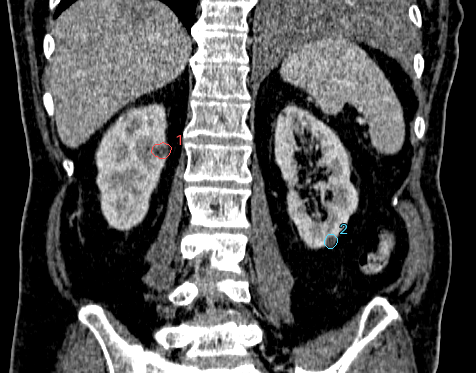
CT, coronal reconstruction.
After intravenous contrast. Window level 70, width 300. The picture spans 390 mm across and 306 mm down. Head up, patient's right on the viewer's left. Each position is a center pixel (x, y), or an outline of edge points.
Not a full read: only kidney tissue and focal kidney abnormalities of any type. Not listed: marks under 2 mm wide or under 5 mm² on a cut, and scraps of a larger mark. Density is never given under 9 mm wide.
Right kidney tissue: outline (152, 104) (158, 104) (164, 108) (165, 120) (167, 124) (167, 128) (165, 129) (165, 140) (167, 145) (155, 147) (153, 152) (160, 157) (167, 158) (164, 162) (162, 171) (159, 175) (157, 186) (154, 188) (152, 192) (151, 197) (149, 199) (147, 212) (143, 217) (141, 223) (130, 230) (119, 230) (116, 227) (110, 225) (103, 214) (102, 197) (97, 183) (97, 177) (99, 173) (97, 166) (98, 150) (105, 135) (108, 132) (108, 130) (114, 125) (115, 119) (119, 115) (130, 108) (146, 108). Left kidney tissue: outline (288, 104) (295, 104) (299, 108) (302, 108) (309, 112) (311, 115) (319, 119) (326, 126) (328, 126) (340, 139) (351, 161) (351, 182) (358, 192) (358, 207) (349, 219) (347, 225) (340, 236) (337, 239) (332, 236) (330, 236) (326, 241) (327, 246) (322, 249) (310, 249) (307, 245) (305, 245) (299, 235) (297, 228) (293, 223) (288, 212) (287, 184) (282, 177) (281, 171) (277, 166) (275, 159) (276, 123) (277, 119) (280, 116) (286, 116) (284, 109).
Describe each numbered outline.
1. Focal abnormality of the right kidney, medial part, 14 by 11 mm, attenuation near 10 HU, close to water in density, lower than the kidney tissue beside it (about 100 HU).
2. The left kidney has a focal abnormality of 10 by 8 mm, lateral lower pole.
Marked but not outlined on the picture:
Right renal focal abnormality, at center (126, 117); only its edge is cut here.
The left kidney has a focal abnormality of 6 by 4 mm, medial upper pole, at center (283, 114).